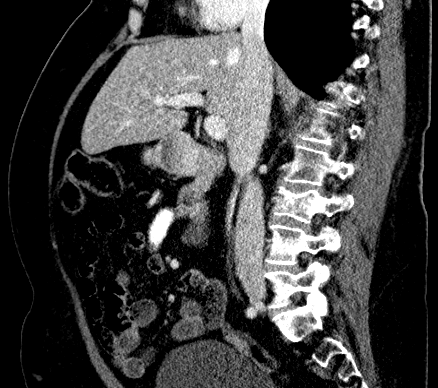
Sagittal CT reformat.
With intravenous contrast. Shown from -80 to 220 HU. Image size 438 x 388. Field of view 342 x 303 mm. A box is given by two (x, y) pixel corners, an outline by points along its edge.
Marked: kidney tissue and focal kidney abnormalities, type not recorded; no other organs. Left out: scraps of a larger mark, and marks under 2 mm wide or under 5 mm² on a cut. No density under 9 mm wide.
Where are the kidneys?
Right kidney (188, 208)-(211, 228).
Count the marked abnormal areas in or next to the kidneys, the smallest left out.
One.
20 mm focal abnormality of the right kidney, at (183, 225)-(209, 246); average density 15 HU.